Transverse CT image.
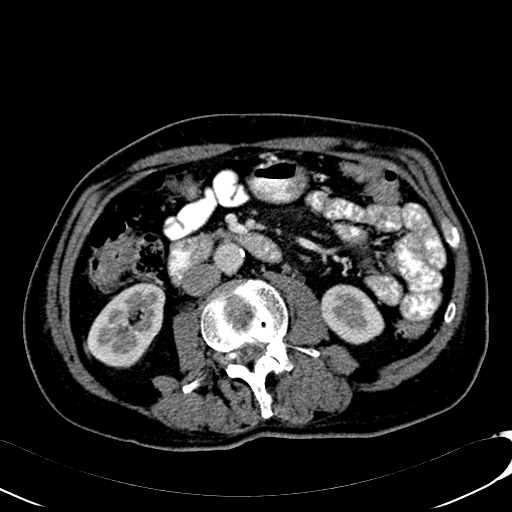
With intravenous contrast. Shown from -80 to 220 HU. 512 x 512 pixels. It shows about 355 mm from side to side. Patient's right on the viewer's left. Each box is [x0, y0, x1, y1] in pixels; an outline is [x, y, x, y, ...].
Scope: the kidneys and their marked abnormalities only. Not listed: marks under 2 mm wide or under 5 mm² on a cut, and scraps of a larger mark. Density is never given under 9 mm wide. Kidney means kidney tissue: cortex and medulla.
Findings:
Right kidney [86, 282, 167, 368]. The left renal parenchyma is at [321, 283, 384, 345]; the slice crosses its lower third.
No lesion is recorded in either kidney on this cut.